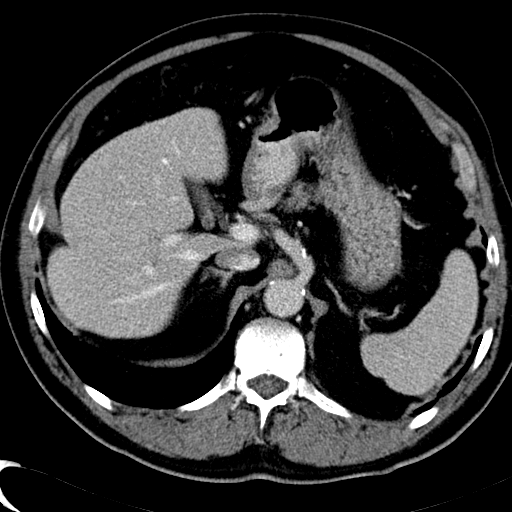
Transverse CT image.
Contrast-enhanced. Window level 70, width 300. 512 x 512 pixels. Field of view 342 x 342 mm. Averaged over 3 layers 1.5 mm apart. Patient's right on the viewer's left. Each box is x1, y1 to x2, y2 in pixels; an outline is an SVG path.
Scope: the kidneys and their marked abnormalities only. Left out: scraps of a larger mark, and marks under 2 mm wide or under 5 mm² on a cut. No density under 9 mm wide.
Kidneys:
No kidney is on this slice, which lies less than 3 cm above the level of the kidneys.